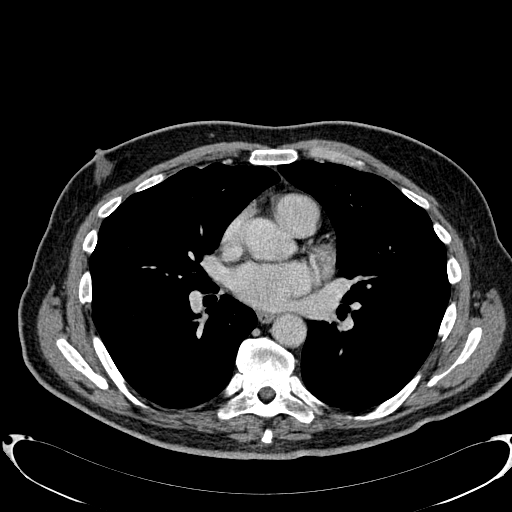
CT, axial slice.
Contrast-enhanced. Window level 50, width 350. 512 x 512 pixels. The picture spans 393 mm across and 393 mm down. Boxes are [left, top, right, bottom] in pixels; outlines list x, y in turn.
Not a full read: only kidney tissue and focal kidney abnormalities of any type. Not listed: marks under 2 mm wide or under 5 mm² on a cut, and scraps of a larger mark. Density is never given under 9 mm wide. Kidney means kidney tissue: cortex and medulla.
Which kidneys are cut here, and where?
The slice lies above the level of the kidneys, by about 15 cm; no kidney tissue is cut.
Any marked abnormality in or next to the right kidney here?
No.
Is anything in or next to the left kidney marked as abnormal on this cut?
No.